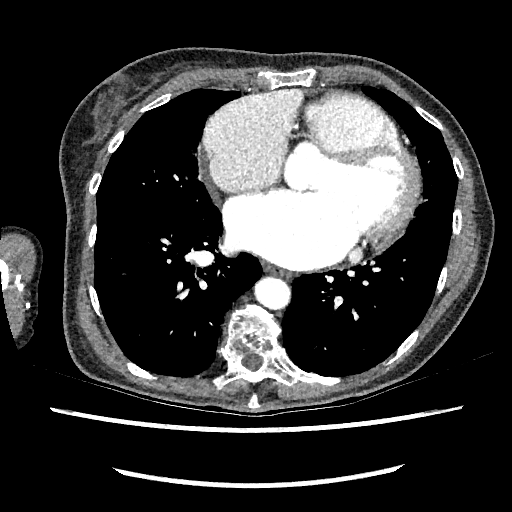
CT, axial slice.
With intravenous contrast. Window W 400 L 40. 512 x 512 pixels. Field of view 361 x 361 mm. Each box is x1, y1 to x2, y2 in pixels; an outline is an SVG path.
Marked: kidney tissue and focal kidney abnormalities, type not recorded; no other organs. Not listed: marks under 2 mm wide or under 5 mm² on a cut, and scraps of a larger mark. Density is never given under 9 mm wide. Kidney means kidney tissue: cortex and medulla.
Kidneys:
No kidney is on this slice, which lies about 6 cm above the level of the kidneys.